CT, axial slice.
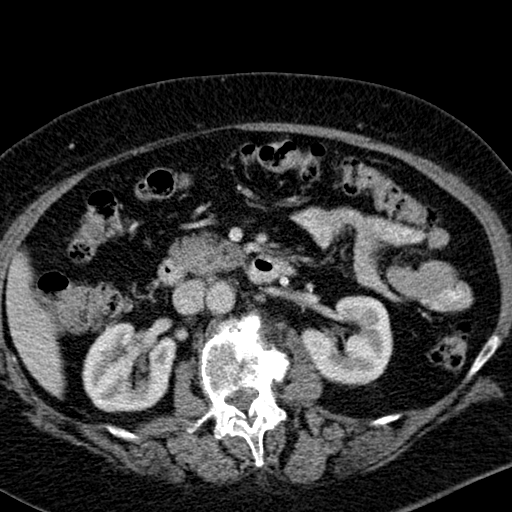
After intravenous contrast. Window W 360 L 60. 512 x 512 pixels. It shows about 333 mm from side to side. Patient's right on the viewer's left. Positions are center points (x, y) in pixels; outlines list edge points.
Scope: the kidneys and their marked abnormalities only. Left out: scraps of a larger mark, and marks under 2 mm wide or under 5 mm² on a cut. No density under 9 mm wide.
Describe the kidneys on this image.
Right kidney tissue: outline (121, 323) (131, 324) (132, 326) (131, 343) (134, 347) (135, 353) (137, 354) (134, 364) (132, 365) (131, 372) (129, 373) (129, 380) (131, 381) (133, 387) (136, 386) (140, 381) (145, 380) (148, 377) (152, 349) (161, 340) (164, 340) (165, 338) (171, 338) (174, 341) (175, 358) (172, 362) (171, 372) (169, 373) (168, 386) (166, 387) (166, 391) (152, 406) (150, 406) (149, 408) (129, 411) (105, 411) (104, 409) (100, 409) (99, 407) (95, 406) (94, 402) (86, 392) (85, 382) (83, 381) (83, 369) (85, 368) (85, 361) (86, 357) (88, 356) (89, 349) (91, 348) (95, 340) (112, 324), at the level of its interpolar region. Left kidney tissue: outline (346, 297) (374, 298) (375, 300) (378, 300) (383, 304) (384, 308) (387, 311) (387, 314) (389, 315) (389, 322) (391, 323) (392, 332) (391, 358) (387, 362) (387, 366) (384, 368) (383, 374) (377, 380) (370, 381) (369, 383) (341, 383) (340, 381) (329, 380) (328, 378) (324, 377) (321, 374) (320, 370) (318, 369) (317, 365) (312, 360) (308, 348) (304, 346) (303, 341) (301, 340) (301, 335) (304, 331) (307, 331) (308, 329) (314, 329) (315, 331) (321, 332) (322, 334) (326, 334) (328, 337) (334, 338) (335, 345) (337, 346) (338, 350) (341, 354) (343, 354) (346, 350) (347, 340) (352, 335) (357, 334) (360, 331) (360, 328) (353, 321) (338, 320) (337, 303) (338, 301), at the level of its interpolar region.
No lesion is recorded in either kidney on this cut.